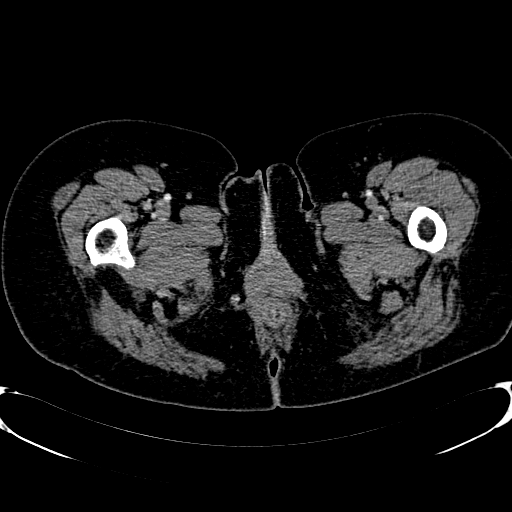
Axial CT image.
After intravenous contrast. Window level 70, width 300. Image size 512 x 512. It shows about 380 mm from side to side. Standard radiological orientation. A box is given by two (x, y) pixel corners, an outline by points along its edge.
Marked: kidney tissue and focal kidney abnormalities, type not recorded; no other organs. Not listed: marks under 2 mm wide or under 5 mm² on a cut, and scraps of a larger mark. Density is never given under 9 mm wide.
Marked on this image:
This slice is about 22 cm below the level of the kidney and shows no kidney.